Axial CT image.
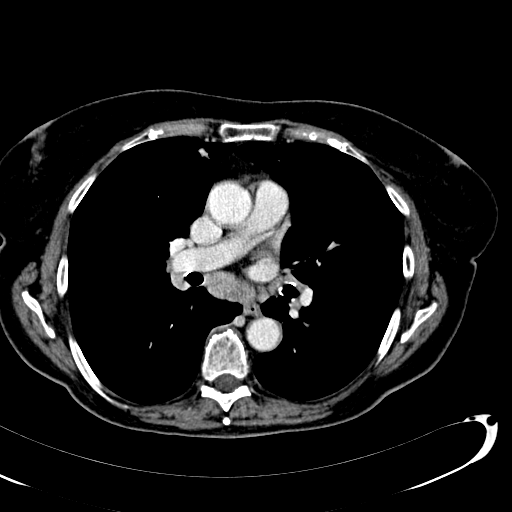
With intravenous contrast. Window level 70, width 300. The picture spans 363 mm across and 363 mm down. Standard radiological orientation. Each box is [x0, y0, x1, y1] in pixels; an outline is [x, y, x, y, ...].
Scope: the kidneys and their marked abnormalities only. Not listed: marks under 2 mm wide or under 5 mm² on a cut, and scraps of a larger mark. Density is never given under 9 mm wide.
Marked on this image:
No kidney is on this slice, which lies roughly 13 cm above the level of the kidneys.